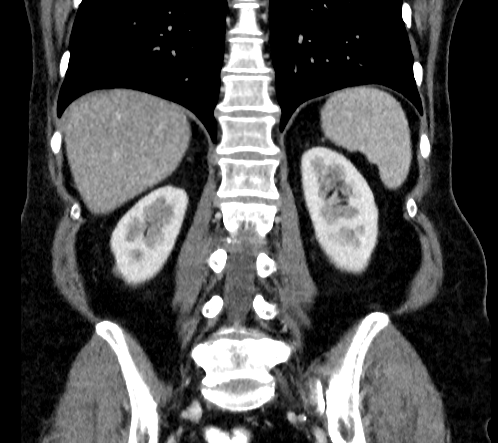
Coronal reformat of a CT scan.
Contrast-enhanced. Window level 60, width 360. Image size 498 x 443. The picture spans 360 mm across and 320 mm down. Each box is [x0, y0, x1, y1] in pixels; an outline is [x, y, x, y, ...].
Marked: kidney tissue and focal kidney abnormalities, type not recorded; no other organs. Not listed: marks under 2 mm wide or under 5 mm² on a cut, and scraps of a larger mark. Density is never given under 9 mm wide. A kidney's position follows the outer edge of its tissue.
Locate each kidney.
Right kidney [110, 184, 189, 284]. Left kidney tissue: [300, 144, 379, 274].
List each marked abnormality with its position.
No focal abnormality is marked in either kidney on this image.